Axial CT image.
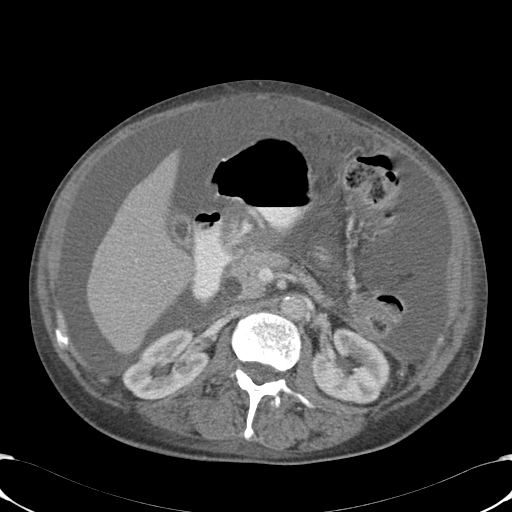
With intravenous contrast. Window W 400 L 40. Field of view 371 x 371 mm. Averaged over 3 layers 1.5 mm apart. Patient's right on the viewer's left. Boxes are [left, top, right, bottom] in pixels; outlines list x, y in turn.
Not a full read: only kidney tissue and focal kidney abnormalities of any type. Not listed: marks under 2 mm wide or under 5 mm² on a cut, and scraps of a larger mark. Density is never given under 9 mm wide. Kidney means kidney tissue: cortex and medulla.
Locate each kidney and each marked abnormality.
Right kidney tissue: outline [178, 330, 188, 330, 192, 333, 192, 347, 201, 349, 201, 351, 206, 353, 208, 357, 206, 368, 201, 372, 199, 377, 197, 377, 192, 384, 180, 389, 174, 395, 162, 397, 161, 399, 141, 399, 140, 397, 135, 396, 134, 393, 127, 388, 124, 382, 125, 373, 127, 373, 128, 368, 133, 366, 138, 361, 142, 352, 150, 344, 152, 344, 163, 335, 173, 333, 174, 331]. Left kidney tissue: outline [338, 330, 349, 331, 369, 340, 380, 350, 385, 361, 386, 359, 386, 363, 388, 366, 387, 381, 385, 379, 384, 381, 379, 394, 374, 401, 369, 403, 342, 401, 325, 393, 316, 383, 314, 377, 313, 361, 316, 354, 321, 351, 323, 353, 333, 353, 329, 356, 338, 362, 340, 369, 344, 374, 351, 376, 355, 373, 357, 369, 358, 364, 355, 360, 349, 358, 342, 358, 337, 350, 338, 349, 336, 346, 335, 334], cut through its mid portion.
No focal abnormality is marked in either kidney on this image.